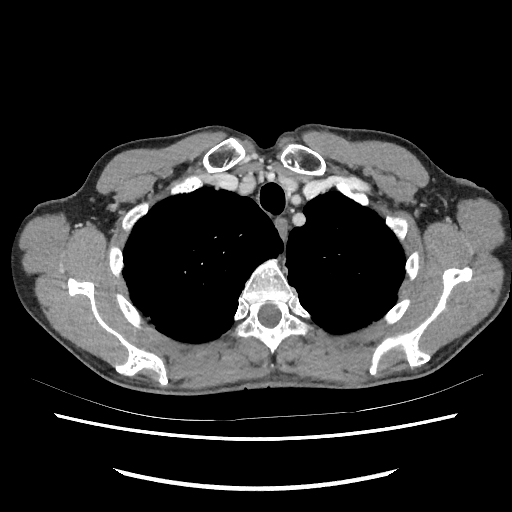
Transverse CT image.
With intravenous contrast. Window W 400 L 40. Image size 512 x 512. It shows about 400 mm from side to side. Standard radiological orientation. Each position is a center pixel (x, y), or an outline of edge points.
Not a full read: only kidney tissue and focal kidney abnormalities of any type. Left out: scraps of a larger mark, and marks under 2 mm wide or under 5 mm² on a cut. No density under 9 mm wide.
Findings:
This slice is roughly 23 cm above the level of the kidneys and shows no kidney.